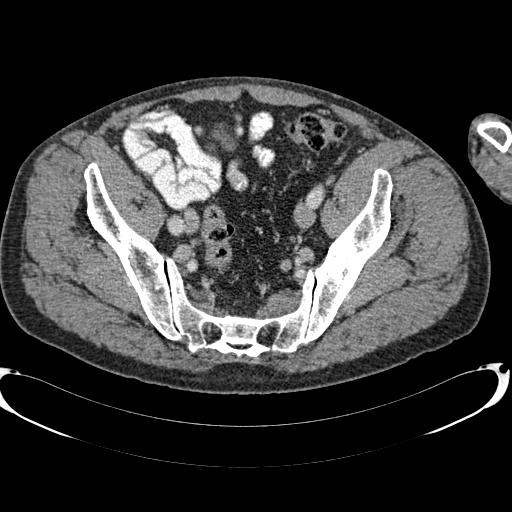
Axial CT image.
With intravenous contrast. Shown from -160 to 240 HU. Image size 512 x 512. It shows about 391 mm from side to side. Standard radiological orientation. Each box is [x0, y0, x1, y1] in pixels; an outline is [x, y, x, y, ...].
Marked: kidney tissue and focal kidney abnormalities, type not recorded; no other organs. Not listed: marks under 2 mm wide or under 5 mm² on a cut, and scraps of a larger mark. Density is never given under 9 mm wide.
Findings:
This slice is roughly 11 cm below the level of the kidneys and shows no kidney.